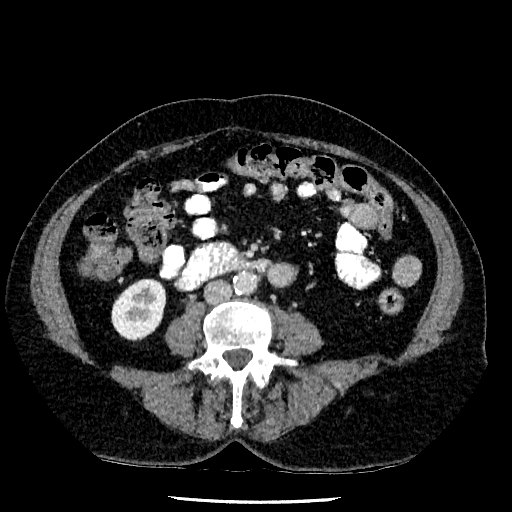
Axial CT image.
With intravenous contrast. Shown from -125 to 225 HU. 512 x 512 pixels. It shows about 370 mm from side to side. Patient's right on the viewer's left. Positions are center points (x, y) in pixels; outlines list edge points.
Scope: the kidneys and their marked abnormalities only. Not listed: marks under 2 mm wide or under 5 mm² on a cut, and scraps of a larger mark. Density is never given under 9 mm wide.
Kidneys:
Right kidney tissue: outline (145, 279) (156, 281) (163, 290) (164, 306) (162, 316) (158, 325) (152, 331) (138, 339) (132, 339) (121, 333) (114, 325) (112, 320) (112, 312) (120, 295) (134, 284), at the level of its lower pole. The left kidney is not seen on this cut.
No focal abnormality is marked in the right kidney on this image.